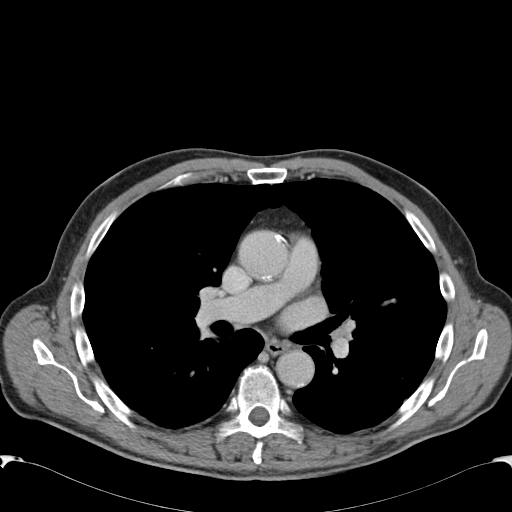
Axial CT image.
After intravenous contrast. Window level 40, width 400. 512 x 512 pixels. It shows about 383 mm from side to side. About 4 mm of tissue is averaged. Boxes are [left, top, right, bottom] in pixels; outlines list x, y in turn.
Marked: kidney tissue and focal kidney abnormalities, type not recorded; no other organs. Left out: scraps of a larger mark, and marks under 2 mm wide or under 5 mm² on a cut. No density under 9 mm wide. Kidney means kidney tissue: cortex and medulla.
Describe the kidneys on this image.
No kidney is on this slice, which lies about 13 cm above the level of the kidneys.